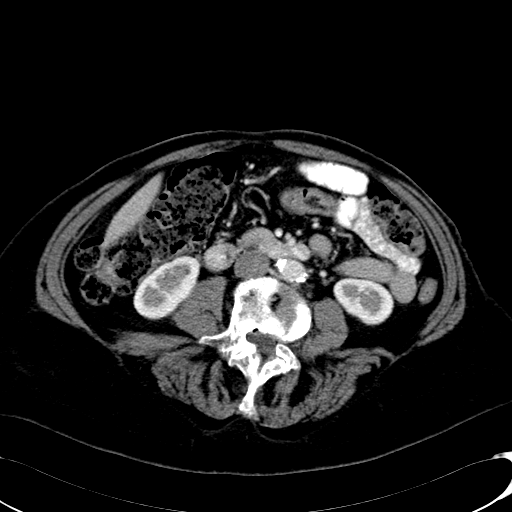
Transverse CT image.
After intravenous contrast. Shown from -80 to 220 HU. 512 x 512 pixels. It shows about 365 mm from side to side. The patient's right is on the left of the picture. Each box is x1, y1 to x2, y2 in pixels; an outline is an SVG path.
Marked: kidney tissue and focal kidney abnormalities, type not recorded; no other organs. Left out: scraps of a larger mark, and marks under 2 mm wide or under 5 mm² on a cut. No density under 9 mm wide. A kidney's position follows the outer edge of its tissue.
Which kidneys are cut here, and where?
Right kidney tissue: outline M183 256L195 258L198 261L199 265L198 276L196 277L194 288L192 289L187 299L183 300L180 304H178L177 307L166 317L157 318L154 320L153 318L142 316L134 306V297L136 294L137 286L151 272L156 271L163 265L167 264L168 262L173 261L175 258Z; the slice crosses its lower pole. Left kidney tissue: outline M341 279H368L369 281H373L382 285L389 292L391 298L393 299V309L391 310L390 316L382 323L366 324L360 318L348 313L338 302L334 293L335 283Z, at the level of its lower pole.
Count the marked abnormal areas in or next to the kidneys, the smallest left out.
One.
Focal abnormality of the right kidney, at x1=184 y1=268 x2=191 y2=275; under 5 mm on this cut.
No focal abnormality is recorded in the left kidney on this cut.